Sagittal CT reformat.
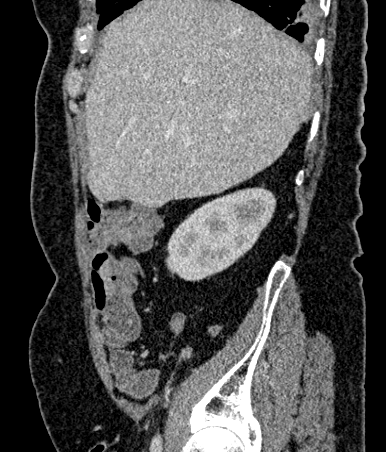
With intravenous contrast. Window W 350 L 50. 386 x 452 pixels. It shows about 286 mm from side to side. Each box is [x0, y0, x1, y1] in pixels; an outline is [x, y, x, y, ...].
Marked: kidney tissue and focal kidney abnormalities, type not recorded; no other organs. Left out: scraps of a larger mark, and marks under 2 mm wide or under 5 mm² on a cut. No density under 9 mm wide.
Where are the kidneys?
The right renal parenchyma is at [166, 186, 278, 282].
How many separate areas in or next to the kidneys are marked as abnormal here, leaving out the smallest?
None.
The right kidney shows no marked abnormality here.